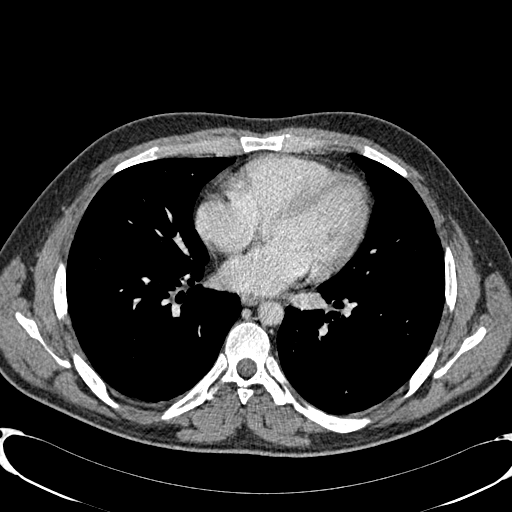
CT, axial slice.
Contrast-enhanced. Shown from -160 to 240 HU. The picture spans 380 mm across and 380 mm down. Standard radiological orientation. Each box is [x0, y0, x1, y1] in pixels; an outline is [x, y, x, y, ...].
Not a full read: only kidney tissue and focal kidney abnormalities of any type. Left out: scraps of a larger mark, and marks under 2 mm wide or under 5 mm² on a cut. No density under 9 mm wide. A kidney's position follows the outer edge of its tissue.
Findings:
The slice lies above the level of the kidneys, by roughly 10 cm; no kidney tissue is cut.